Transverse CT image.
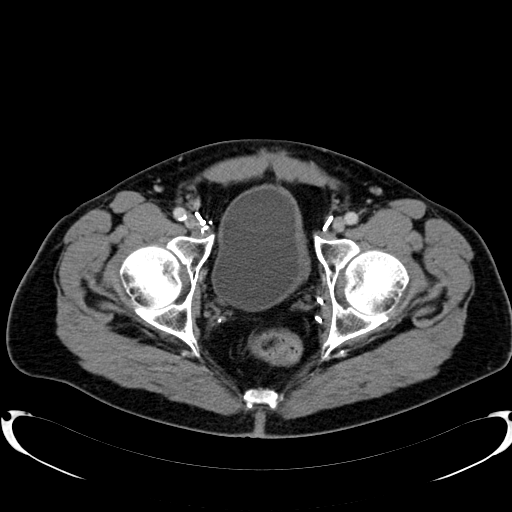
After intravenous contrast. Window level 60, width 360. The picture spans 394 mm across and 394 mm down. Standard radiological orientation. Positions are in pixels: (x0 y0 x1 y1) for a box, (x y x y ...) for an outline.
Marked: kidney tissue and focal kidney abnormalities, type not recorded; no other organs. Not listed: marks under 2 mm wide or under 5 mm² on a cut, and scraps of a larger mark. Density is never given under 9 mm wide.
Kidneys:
The slice lies below the level of the kidneys, by about 17 cm; no kidney tissue is cut.